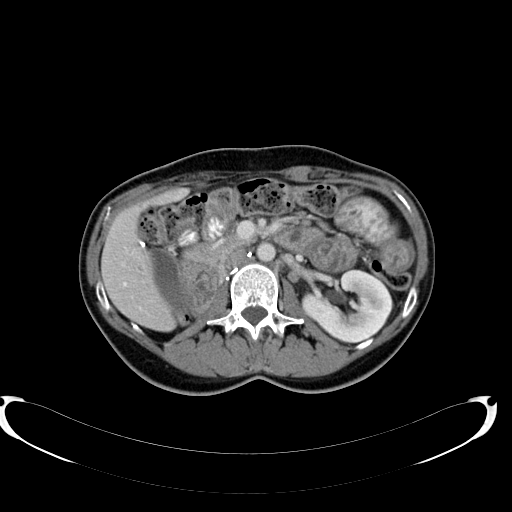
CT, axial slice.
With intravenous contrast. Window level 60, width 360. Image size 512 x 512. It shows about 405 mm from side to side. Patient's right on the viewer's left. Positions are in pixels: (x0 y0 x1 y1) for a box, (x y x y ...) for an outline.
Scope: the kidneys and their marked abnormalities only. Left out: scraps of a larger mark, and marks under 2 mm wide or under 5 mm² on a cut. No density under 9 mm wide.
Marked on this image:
The right kidney is absent. Left kidney (302 268 394 344), cut through its interpolar region.